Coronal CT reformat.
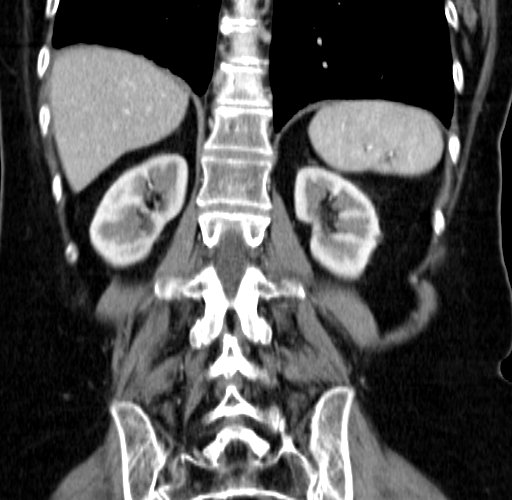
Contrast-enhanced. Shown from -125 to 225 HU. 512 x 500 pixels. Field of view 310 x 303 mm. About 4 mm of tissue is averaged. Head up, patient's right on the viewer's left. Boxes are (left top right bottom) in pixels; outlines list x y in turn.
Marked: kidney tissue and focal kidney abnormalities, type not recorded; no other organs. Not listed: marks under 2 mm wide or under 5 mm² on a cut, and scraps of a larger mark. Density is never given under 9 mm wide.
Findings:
The right renal parenchyma is at (88 150 189 267). The left renal parenchyma is at (293 162 382 277).
The left kidney has a lesion of 6 x 5 mm, lateral part, at (373 234 384 245).
No focal abnormality is marked in the right kidney on this image.